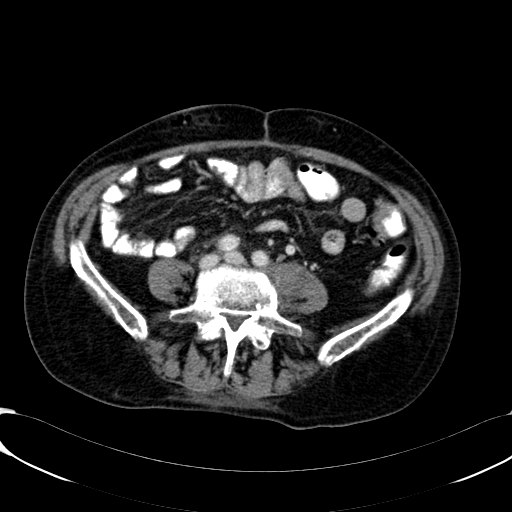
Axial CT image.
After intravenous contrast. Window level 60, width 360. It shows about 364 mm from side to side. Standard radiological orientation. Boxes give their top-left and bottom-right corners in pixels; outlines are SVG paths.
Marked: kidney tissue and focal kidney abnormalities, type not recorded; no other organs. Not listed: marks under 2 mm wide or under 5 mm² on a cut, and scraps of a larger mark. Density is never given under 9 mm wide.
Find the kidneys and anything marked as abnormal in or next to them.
No kidney is on this slice, which lies less than 3 cm below the level of the kidneys.